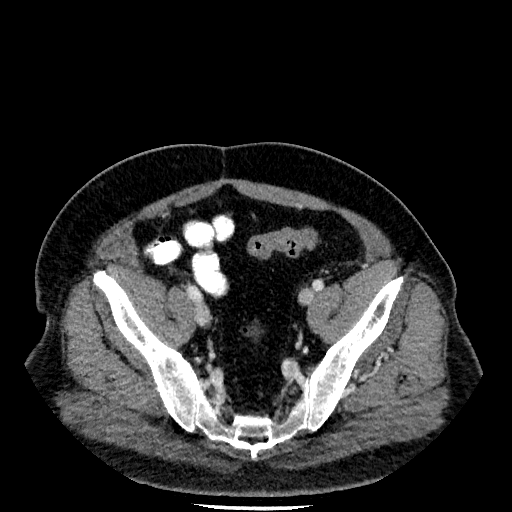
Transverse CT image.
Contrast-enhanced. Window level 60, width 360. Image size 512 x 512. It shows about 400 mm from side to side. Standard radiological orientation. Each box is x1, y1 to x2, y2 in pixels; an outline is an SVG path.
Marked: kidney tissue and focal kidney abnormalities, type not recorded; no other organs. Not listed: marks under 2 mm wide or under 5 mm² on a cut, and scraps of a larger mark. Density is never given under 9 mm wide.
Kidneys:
This slice is about 10 cm below the level of the kidney and shows no kidney.